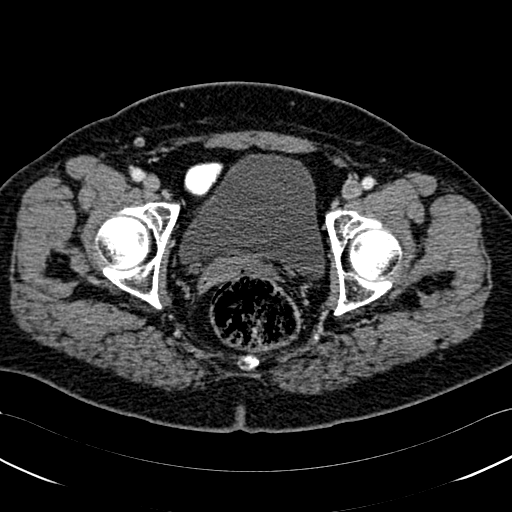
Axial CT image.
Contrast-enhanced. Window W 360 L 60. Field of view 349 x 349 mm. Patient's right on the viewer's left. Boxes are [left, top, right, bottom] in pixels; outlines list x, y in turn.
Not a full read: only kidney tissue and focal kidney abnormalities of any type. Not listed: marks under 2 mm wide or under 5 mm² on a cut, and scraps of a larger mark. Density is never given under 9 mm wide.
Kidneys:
The slice lies below the level of the kidneys, by roughly 15 cm; no kidney tissue is cut.